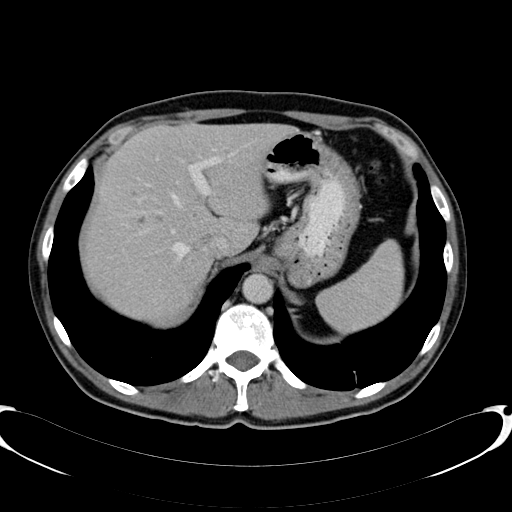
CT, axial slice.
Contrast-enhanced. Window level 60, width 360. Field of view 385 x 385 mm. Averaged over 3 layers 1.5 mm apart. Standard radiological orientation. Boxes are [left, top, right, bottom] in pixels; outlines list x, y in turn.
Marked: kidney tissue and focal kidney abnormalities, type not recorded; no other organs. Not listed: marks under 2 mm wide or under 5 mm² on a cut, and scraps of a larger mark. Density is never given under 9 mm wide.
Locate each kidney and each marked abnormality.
No kidney is on this slice, which lies less than 3 cm above the level of the kidneys.